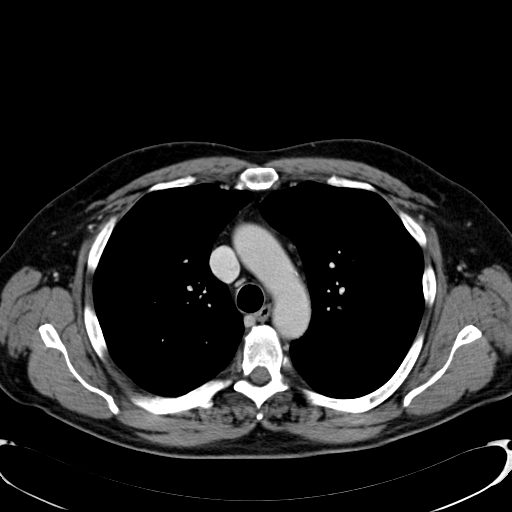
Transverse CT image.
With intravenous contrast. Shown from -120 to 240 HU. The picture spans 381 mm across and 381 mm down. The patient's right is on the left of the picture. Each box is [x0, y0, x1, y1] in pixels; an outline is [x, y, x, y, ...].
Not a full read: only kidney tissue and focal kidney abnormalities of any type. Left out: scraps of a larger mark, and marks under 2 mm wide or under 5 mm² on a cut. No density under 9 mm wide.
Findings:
This slice is roughly 21 cm above the level of the kidneys and shows no kidney.